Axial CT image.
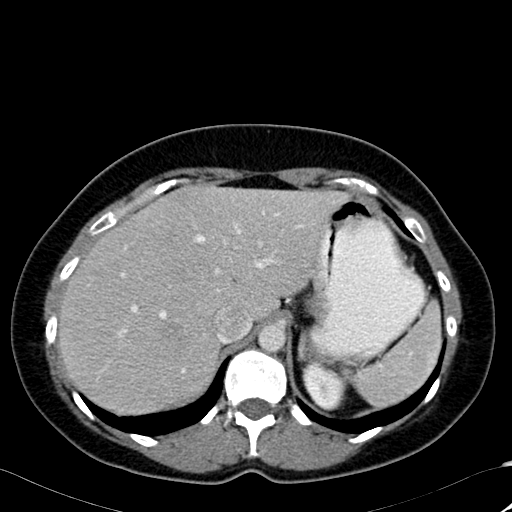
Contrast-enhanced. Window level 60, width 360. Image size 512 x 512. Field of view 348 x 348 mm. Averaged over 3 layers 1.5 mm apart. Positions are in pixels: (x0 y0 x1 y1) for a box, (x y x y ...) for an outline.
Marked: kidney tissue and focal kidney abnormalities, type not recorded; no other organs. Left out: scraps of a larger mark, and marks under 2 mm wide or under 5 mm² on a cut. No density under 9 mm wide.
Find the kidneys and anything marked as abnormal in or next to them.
No right kidney on this image. Left kidney tissue: outline (311 364 326 368 329 371 336 372 340 377 341 389 343 395 338 407 334 409 323 409 310 395 304 382 304 370 307 366), cut through its upper pole.
The left kidney shows no marked abnormality here.